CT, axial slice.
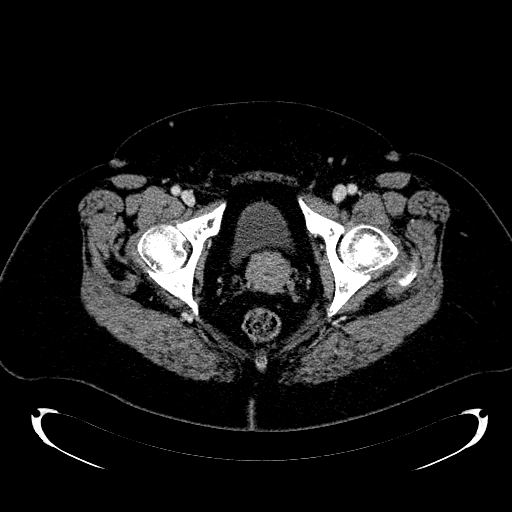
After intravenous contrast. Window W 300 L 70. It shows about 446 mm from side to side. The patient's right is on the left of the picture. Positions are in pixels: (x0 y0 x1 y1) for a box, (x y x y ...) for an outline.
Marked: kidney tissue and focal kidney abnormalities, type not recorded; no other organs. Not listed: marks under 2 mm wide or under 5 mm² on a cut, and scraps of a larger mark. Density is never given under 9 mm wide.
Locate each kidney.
The slice lies below the level of the kidneys, by about 15 cm; no kidney tissue is cut.
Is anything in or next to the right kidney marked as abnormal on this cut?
No.
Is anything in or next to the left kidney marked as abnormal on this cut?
No.